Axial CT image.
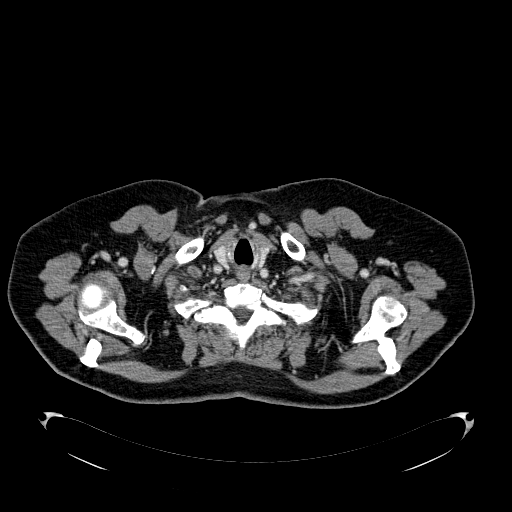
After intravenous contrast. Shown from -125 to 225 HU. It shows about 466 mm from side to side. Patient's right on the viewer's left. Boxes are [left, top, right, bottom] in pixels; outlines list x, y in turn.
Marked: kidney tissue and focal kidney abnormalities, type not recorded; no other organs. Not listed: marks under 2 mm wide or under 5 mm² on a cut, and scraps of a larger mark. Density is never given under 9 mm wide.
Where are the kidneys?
No kidney is on this slice, which lies roughly 30 cm above the level of the kidneys.
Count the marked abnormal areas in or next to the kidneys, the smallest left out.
None.